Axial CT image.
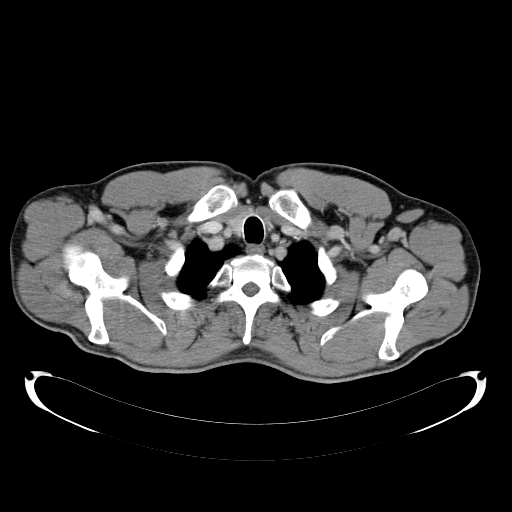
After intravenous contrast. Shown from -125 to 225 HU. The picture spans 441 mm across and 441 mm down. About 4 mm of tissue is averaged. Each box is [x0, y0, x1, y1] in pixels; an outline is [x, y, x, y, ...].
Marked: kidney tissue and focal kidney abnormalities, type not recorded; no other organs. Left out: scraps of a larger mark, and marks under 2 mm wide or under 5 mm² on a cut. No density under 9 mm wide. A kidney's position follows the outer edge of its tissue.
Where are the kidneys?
No kidney is on this slice, which lies about 28 cm above the level of the kidneys.
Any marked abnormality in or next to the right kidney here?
No.
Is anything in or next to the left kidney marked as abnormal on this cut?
No.